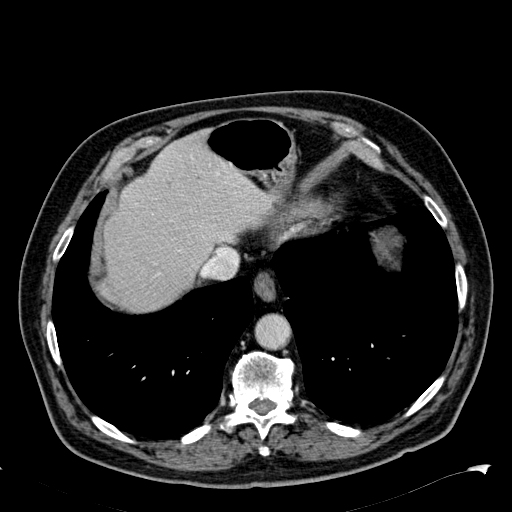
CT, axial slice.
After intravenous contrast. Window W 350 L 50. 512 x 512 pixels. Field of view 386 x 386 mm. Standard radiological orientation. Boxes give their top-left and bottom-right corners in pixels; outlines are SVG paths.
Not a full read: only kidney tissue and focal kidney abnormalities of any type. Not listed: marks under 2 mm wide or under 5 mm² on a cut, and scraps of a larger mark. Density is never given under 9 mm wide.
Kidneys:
The slice lies above the level of the kidney, by about 8 cm; no kidney tissue is cut.